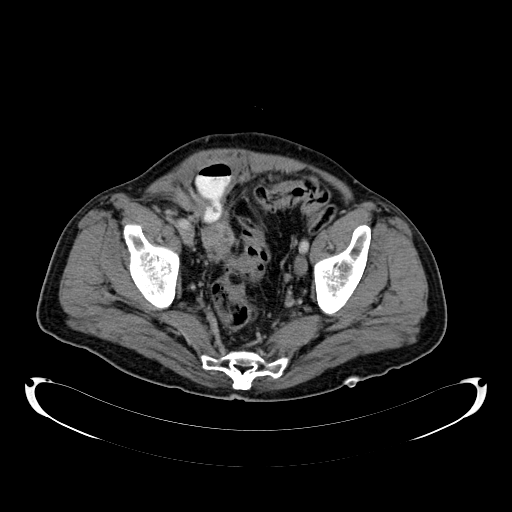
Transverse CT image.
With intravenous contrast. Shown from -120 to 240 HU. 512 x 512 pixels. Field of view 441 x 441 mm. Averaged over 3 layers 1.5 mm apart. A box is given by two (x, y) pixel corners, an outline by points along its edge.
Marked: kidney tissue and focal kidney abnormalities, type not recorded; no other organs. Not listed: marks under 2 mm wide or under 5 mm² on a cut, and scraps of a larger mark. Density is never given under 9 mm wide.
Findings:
This slice is about 8 cm below the level of the kidneys and shows no kidney.